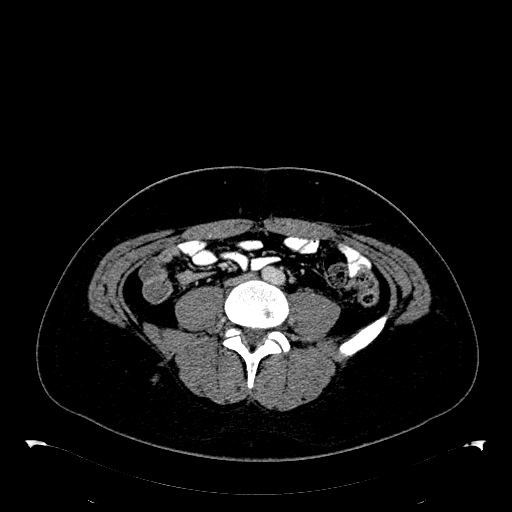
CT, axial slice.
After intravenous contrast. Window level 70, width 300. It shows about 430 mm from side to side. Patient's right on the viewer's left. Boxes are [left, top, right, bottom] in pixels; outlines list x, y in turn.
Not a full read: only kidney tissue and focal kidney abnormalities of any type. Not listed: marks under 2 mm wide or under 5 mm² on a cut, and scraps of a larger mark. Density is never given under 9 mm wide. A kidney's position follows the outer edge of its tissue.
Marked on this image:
No kidney is on this slice, which lies roughly 5 cm below the level of the kidneys.